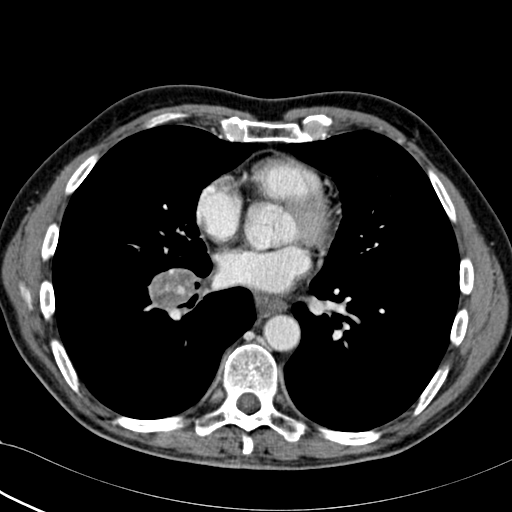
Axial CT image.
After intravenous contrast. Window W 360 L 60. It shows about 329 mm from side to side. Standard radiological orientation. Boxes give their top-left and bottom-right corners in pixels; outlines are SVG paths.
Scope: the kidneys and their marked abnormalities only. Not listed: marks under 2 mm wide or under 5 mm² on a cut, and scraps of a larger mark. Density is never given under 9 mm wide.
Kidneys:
This slice is about 11 cm above the level of the kidney and shows no kidney.